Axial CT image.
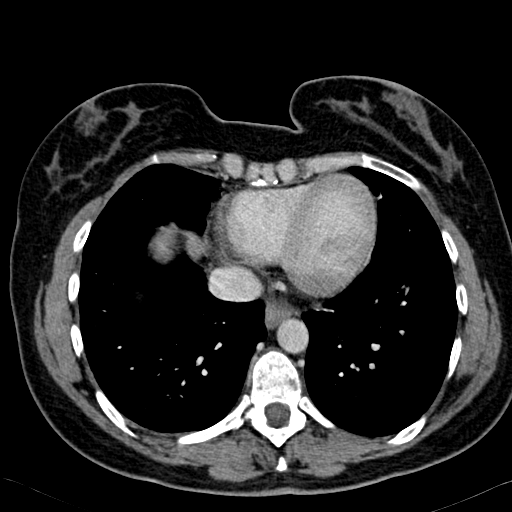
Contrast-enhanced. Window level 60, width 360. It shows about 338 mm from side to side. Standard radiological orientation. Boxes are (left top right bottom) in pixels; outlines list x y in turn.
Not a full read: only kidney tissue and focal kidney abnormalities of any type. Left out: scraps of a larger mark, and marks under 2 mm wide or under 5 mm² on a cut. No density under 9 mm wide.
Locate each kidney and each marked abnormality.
The slice lies above the level of the kidneys, by about 5 cm; no kidney tissue is cut.